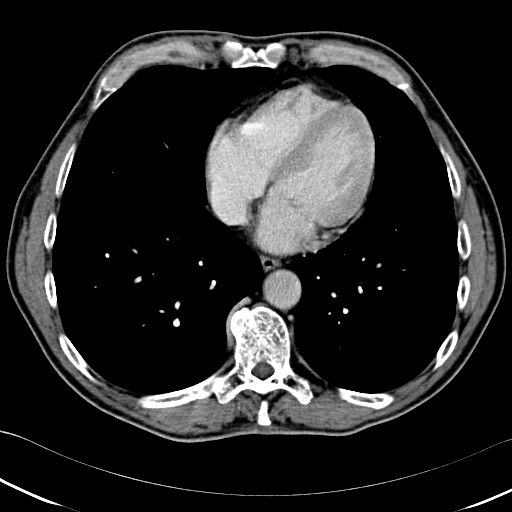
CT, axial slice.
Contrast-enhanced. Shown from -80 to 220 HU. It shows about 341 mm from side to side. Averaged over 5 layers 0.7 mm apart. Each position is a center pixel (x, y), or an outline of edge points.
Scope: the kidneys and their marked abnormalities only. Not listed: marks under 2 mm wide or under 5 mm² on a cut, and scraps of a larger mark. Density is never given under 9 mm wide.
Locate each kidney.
The slice lies above the level of the kidneys, by about 6 cm; no kidney tissue is cut.
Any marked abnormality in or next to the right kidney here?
No.
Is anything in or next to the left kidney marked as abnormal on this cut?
No.